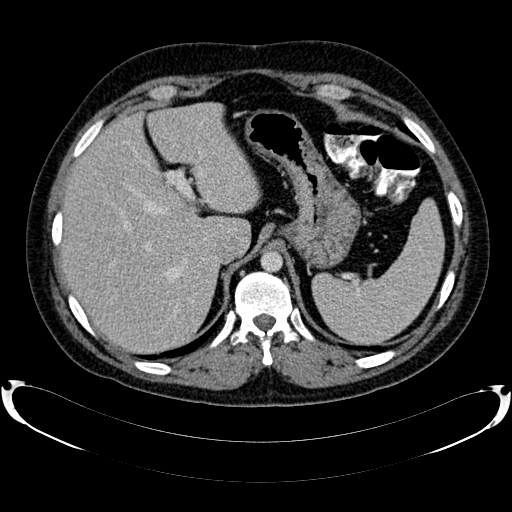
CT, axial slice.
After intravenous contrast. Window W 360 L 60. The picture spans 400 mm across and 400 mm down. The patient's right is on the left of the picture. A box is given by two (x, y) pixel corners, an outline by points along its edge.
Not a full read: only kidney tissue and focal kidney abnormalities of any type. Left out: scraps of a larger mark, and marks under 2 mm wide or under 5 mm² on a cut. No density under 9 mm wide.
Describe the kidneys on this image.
The slice lies above the level of the kidneys, by about 4 cm; no kidney tissue is cut.